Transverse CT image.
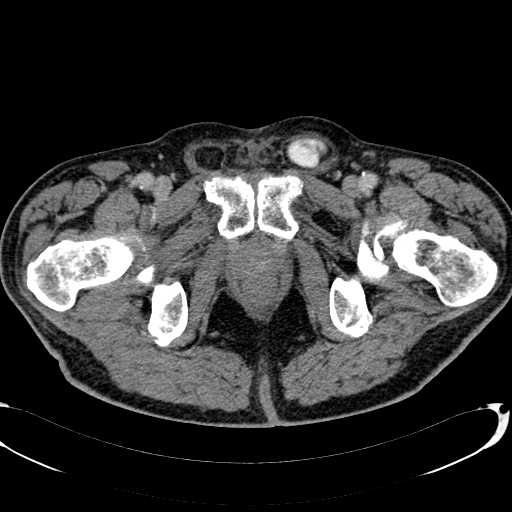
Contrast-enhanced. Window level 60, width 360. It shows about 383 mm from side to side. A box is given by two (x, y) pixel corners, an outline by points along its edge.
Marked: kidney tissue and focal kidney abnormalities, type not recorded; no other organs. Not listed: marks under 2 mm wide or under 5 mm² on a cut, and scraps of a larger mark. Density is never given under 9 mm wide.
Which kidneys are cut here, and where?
The slice lies below the level of the kidneys, by about 13 cm; no kidney tissue is cut.
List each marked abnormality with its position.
None.